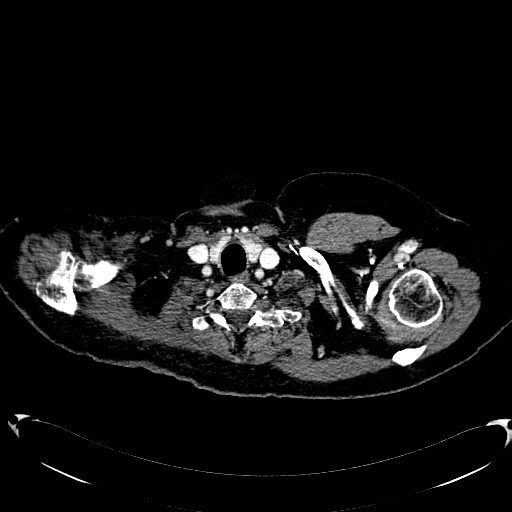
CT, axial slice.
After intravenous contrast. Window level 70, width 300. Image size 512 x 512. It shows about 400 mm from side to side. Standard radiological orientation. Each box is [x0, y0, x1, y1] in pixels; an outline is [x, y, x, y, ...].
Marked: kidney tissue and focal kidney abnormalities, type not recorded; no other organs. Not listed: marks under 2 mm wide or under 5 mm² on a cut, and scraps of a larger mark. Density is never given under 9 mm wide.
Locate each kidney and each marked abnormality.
No kidney is on this slice, which lies about 26 cm above the level of the kidneys.